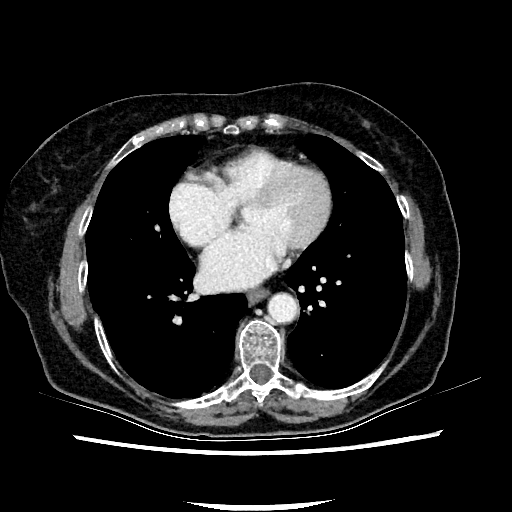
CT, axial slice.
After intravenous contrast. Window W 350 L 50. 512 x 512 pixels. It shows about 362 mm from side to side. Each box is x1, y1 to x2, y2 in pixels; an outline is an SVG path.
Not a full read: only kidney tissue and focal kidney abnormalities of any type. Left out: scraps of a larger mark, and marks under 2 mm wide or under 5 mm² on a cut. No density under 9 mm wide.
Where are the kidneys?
This slice is about 10 cm above the level of the kidneys and shows no kidney.
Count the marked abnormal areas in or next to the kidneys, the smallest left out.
None.